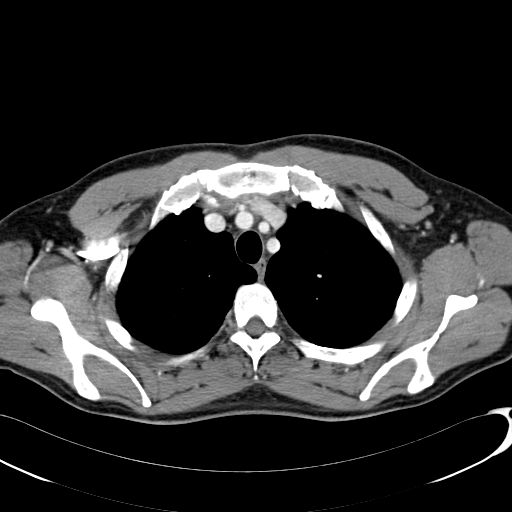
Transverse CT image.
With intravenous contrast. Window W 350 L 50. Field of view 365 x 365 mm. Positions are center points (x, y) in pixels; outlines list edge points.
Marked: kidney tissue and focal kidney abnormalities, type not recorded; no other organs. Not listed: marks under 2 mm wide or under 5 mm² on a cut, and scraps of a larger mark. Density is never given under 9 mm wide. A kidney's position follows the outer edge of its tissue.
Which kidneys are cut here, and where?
No kidney is on this slice, which lies roughly 24 cm above the level of the kidneys.
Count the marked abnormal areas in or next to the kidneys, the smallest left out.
None.